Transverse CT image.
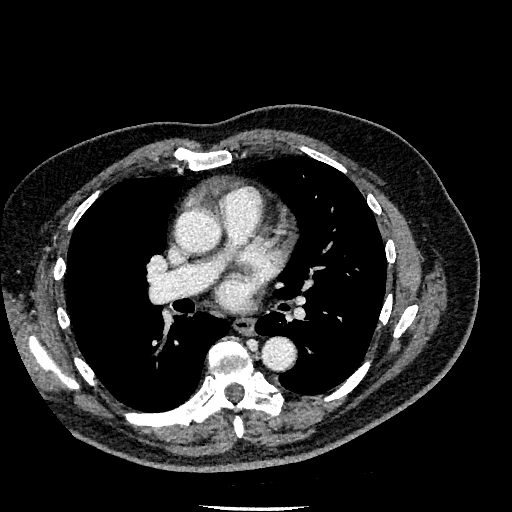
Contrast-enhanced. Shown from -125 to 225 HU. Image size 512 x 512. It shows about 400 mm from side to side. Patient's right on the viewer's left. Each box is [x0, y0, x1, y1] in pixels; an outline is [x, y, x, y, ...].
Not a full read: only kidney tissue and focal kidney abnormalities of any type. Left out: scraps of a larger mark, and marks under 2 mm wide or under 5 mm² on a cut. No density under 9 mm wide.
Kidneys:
The slice lies above the level of the kidney, by roughly 11 cm; no kidney tissue is cut.